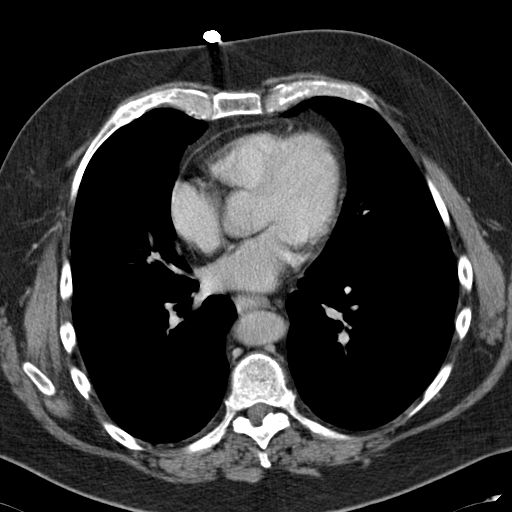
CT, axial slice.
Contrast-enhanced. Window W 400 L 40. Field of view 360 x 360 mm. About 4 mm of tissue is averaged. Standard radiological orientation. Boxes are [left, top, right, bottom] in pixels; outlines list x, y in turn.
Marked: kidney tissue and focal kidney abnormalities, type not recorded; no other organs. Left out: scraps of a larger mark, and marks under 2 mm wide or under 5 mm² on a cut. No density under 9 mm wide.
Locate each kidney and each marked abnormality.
The slice lies above the level of the kidneys, by roughly 11 cm; no kidney tissue is cut.